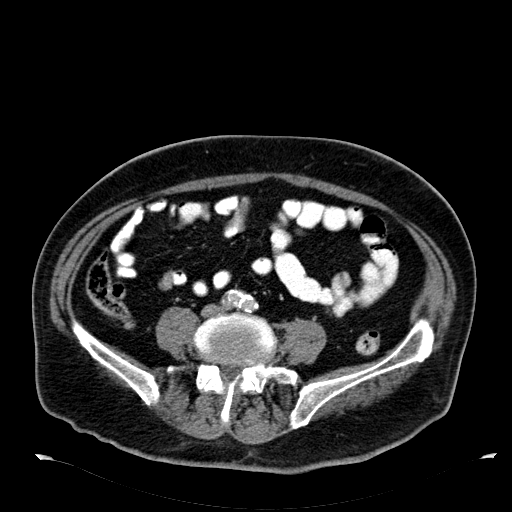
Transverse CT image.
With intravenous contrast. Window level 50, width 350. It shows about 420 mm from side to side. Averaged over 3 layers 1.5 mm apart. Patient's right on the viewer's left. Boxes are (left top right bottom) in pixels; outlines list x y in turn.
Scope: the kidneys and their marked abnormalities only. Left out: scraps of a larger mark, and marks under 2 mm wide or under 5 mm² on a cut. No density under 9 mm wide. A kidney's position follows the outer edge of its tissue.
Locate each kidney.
This slice is about 6 cm below the level of the kidneys and shows no kidney.
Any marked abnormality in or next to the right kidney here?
No.
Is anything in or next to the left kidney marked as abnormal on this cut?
No.